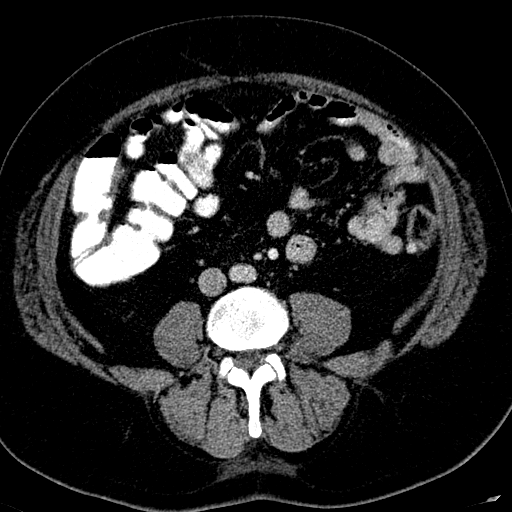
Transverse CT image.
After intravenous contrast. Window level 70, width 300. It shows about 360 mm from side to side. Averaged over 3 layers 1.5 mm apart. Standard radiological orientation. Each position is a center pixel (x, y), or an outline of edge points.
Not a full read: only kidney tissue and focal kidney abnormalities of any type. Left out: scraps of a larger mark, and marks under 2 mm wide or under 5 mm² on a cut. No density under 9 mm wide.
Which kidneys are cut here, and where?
This slice is less than 3 cm below the level of the kidneys and shows no kidney.
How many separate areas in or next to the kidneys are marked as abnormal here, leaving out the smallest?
None.